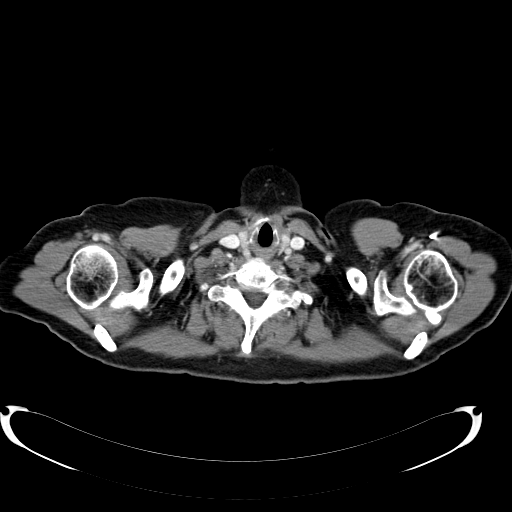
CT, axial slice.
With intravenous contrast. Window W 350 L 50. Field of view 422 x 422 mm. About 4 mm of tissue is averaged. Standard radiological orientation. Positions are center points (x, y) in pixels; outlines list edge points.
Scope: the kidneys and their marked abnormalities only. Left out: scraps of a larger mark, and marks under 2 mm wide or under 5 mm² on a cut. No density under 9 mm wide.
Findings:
This slice is roughly 24 cm above the level of the kidneys and shows no kidney.